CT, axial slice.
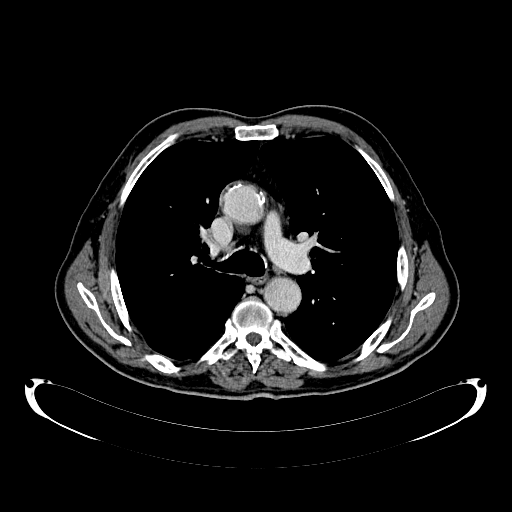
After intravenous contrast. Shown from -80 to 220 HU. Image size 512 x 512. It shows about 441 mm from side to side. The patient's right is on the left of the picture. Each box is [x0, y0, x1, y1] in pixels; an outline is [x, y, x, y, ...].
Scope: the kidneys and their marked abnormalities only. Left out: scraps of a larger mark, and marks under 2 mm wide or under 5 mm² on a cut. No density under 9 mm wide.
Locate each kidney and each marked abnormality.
The slice lies above the level of the kidneys, by about 16 cm; no kidney tissue is cut.